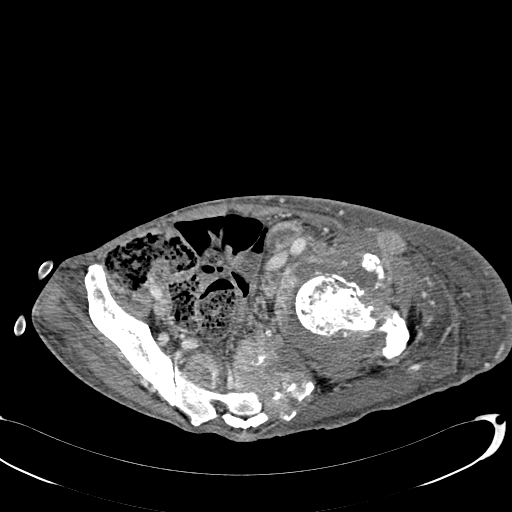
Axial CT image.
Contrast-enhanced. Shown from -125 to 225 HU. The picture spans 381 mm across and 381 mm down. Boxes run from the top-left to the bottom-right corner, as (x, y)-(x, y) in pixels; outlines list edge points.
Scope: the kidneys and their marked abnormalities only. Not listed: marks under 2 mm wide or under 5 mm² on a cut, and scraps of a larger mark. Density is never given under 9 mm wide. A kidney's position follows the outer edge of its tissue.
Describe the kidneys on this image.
This slice is roughly 7 cm below the level of the kidney and shows no kidney.